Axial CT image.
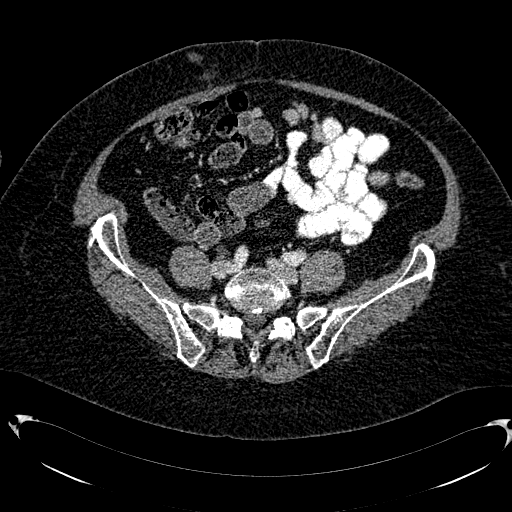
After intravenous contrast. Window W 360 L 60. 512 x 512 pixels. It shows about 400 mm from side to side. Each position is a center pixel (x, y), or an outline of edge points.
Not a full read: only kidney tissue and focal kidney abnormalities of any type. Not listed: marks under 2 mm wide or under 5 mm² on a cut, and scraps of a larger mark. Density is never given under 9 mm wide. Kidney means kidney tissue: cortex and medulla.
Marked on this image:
This slice is roughly 3 cm below the level of the kidneys and shows no kidney.